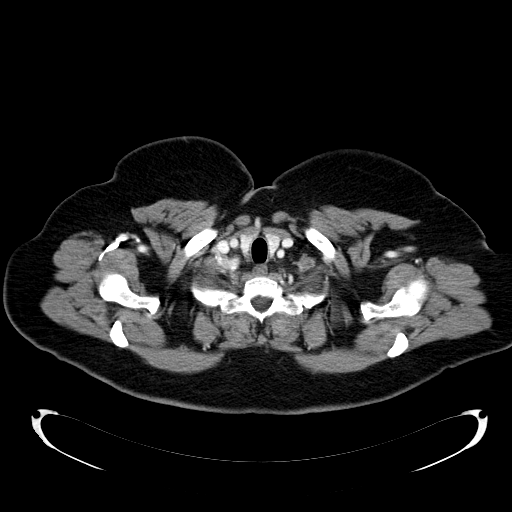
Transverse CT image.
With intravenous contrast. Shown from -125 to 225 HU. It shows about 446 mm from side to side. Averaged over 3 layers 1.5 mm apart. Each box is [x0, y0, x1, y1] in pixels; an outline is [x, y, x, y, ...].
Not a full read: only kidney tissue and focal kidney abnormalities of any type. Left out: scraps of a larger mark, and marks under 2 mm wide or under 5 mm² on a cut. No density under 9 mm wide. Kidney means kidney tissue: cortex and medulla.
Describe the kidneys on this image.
This slice is roughly 26 cm above the level of the kidneys and shows no kidney.